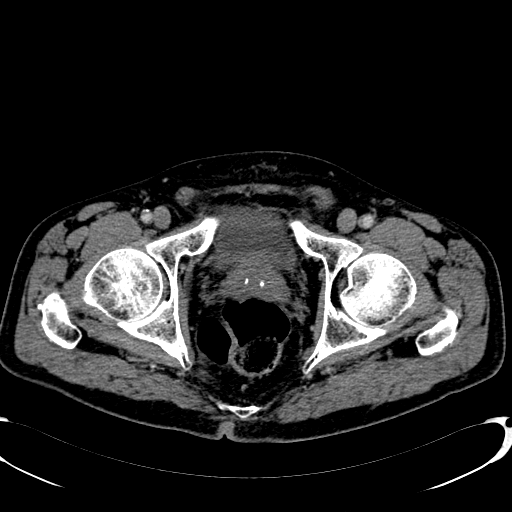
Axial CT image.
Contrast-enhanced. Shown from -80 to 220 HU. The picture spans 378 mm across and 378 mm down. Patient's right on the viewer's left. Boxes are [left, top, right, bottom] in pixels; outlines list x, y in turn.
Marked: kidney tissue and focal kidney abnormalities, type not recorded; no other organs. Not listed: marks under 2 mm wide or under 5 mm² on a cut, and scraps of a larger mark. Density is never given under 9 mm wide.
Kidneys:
No kidney is on this slice, which lies roughly 14 cm below the level of the kidneys.